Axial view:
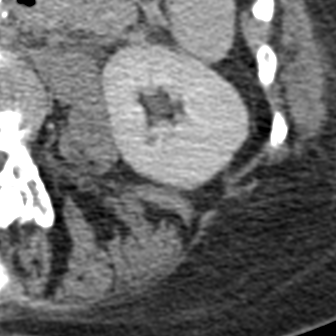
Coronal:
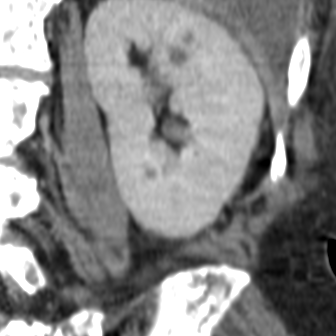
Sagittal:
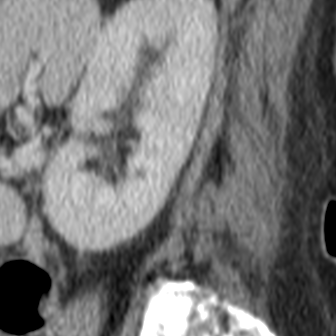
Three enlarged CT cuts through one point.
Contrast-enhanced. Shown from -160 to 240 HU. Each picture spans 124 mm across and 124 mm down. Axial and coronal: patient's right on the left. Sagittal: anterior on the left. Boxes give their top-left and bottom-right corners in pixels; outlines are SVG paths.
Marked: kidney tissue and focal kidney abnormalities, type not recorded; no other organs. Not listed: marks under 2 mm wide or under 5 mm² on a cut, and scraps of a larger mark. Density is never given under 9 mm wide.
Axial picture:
Left kidney tissue: outline M130 46H167L173 51L184 53L191 58L212 67L236 86V89L248 105V134L243 144L234 155V160L222 172L218 173L212 179H208L196 188L181 189L172 184H158L150 179L141 177L122 158V155L115 144V139L110 131V115L103 99V64L111 56Z.
- Left renal abnormality, at x1=143 y1=133 x2=159 y2=148; smaller than 5 mm in this plane.
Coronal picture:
Left kidney tissue: outline M107 0H168L177 2L183 8L202 14L219 25L226 27L231 35L241 44L247 56L256 68L258 80L264 95V106L260 121L257 145L245 171L239 191L230 201L226 202L218 210L209 224L199 233L185 234L179 237L160 235L144 228L125 204L120 186L112 168L113 153L107 130V117L101 109L94 94V89L89 77V64L85 54V27L96 8L102 2Z.
Abnormality of the left kidney, at x1=143 y1=166 x2=158 y2=182; under 5 mm on this cut.
8 x 8 mm abnormality of the left kidney, outline M171 46L183 47L189 52V60L182 66H173L169 61L167 52L169 47Z.
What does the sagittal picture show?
Left kidney tissue: outline M130 0H213L217 31L215 53L211 65L210 85L203 106V122L194 137L193 145L188 158L163 207L142 230L130 240L114 249L103 250L100 252H87L80 249H73L53 228L44 204V181L51 153L61 144H66L72 141L74 126L70 122V108L75 100L79 84L88 69V48L91 39L102 28L105 22L121 6Z.
Left renal abnormality, at x1=133 y1=166 x2=148 y2=182; smaller than 5 mm in this plane.
The abnormality at x1=143 y1=133 x2=159 y2=148 (axial), x1=143 y1=166 x2=158 y2=182 (coronal) and x1=133 y1=166 x2=148 y2=182 (sagittal) is one and the same: left kidney, posteromedial part, at the junction of the lower pole and interpolar region, axial size under 5 mm.